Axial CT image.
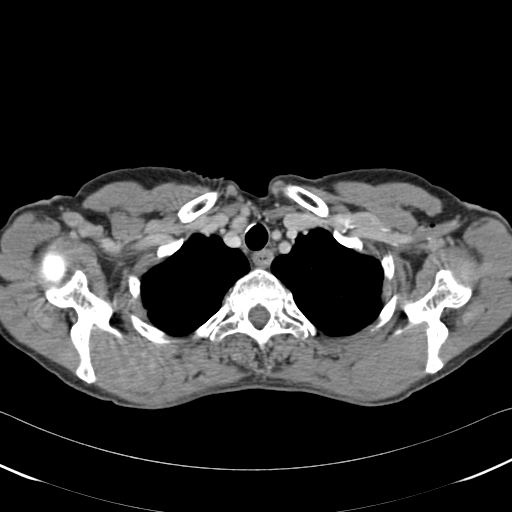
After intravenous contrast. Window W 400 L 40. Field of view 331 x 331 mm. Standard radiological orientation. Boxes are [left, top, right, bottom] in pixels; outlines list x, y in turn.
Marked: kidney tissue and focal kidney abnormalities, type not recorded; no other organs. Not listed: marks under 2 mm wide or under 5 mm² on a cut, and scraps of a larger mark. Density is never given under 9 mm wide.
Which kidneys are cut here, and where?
No kidney is on this slice, which lies about 22 cm above the level of the kidneys.
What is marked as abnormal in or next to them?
None.